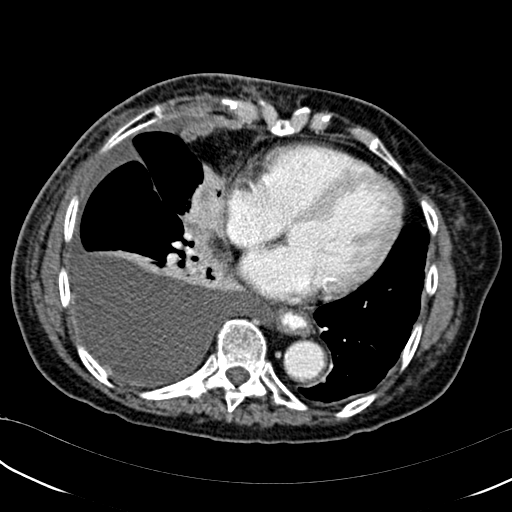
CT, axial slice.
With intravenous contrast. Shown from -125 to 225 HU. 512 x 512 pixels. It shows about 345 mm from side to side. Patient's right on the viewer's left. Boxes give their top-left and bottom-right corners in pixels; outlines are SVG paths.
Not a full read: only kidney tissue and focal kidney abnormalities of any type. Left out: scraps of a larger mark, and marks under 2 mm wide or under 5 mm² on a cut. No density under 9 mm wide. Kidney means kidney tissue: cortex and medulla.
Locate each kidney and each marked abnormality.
This slice is about 7 cm above the level of the kidney and shows no kidney.